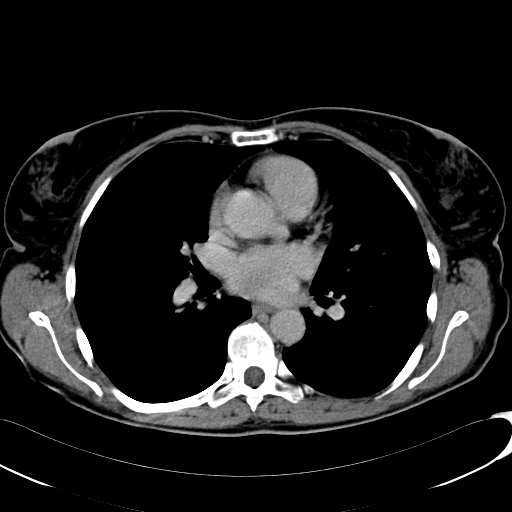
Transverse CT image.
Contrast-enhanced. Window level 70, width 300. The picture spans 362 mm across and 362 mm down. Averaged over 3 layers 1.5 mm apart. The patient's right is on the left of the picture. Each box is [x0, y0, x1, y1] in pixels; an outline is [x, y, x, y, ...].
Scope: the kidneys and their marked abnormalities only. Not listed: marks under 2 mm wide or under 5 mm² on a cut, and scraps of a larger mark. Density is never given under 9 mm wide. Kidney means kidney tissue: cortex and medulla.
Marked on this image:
This slice is about 10 cm above the level of the kidneys and shows no kidney.